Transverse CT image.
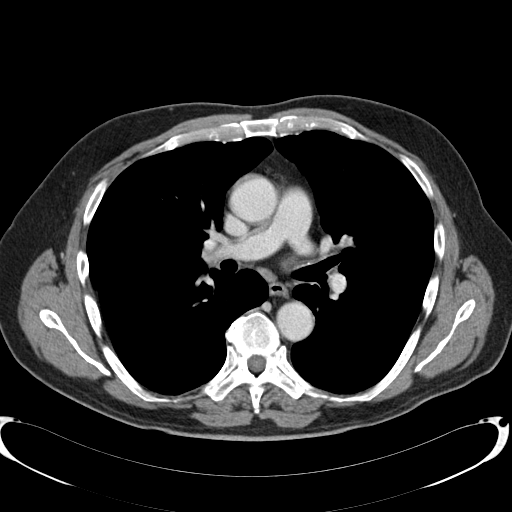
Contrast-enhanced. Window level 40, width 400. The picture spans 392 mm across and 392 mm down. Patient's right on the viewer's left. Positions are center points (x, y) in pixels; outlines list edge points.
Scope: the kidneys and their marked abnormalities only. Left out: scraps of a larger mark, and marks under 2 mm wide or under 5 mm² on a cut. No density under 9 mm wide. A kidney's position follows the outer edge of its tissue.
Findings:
No kidney is on this slice, which lies roughly 15 cm above the level of the kidneys.